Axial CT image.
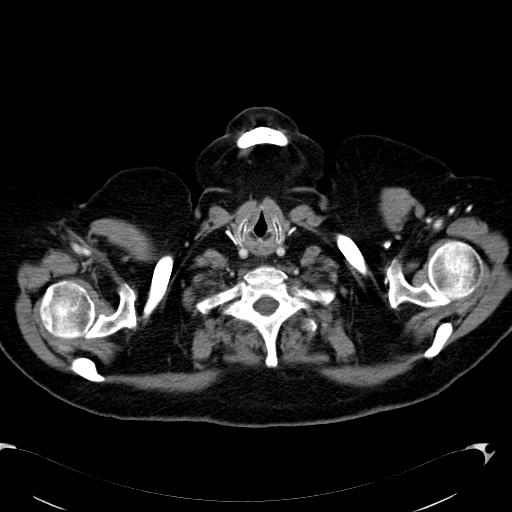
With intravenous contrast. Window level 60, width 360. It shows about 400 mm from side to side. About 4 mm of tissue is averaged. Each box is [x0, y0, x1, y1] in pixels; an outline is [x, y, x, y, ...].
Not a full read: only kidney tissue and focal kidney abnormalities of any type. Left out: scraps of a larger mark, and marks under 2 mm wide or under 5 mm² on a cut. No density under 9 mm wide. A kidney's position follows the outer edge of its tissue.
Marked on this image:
The slice lies above the level of the kidneys, by about 25 cm; no kidney tissue is cut.